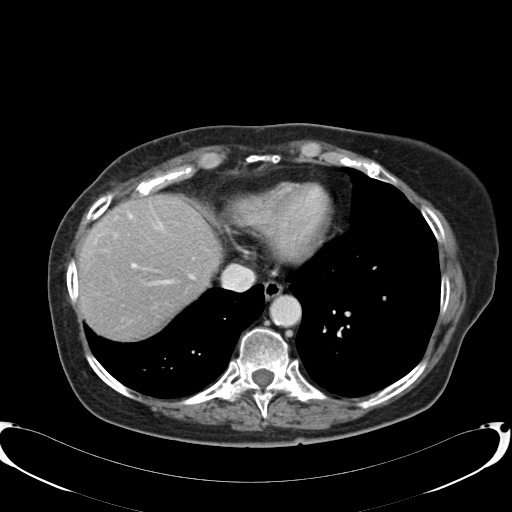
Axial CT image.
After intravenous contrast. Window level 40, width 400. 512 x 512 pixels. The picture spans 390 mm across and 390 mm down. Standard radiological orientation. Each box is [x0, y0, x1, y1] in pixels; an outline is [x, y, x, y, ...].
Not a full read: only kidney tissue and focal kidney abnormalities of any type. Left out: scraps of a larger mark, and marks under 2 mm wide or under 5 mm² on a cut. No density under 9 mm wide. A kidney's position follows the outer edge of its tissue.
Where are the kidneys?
The slice lies above the level of the kidney, by roughly 7 cm; no kidney tissue is cut.
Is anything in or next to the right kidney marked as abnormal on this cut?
No.
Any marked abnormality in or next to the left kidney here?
No.